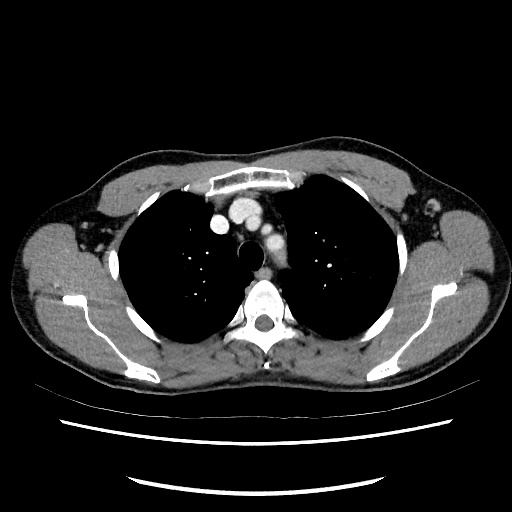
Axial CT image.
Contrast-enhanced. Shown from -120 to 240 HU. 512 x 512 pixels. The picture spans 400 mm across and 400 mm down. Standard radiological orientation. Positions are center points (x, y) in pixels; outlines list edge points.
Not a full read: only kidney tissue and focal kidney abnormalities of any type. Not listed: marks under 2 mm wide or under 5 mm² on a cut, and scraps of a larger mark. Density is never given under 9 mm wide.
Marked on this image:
No kidney is on this slice, which lies roughly 23 cm above the level of the kidneys.